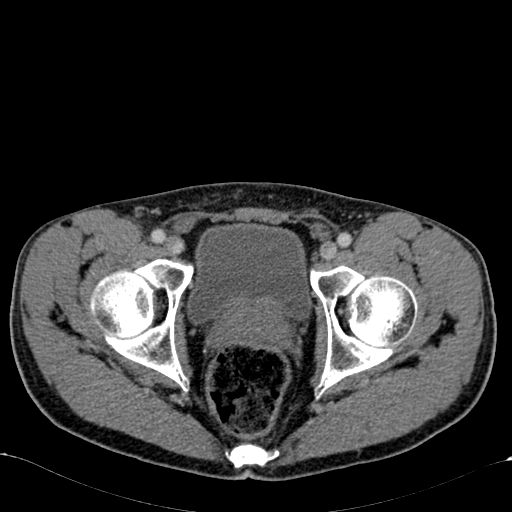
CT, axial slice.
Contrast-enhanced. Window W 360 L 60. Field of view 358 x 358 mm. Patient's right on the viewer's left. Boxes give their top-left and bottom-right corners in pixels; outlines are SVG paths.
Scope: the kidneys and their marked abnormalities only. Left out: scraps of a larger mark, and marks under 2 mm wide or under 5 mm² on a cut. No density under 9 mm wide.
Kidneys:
This slice is about 16 cm below the level of the kidney and shows no kidney.